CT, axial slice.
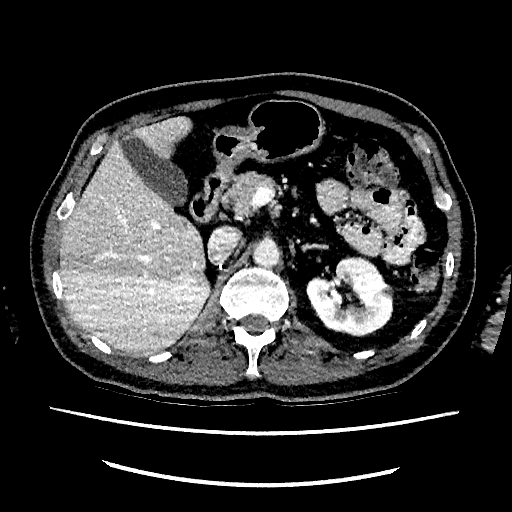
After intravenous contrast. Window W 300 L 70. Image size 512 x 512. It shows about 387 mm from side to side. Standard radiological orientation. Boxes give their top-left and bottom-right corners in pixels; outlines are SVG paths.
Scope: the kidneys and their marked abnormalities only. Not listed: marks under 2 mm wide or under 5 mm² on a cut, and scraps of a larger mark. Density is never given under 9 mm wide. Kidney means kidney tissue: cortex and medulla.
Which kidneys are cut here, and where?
The right kidney is absent. Left kidney tissue: outline M350 257L365 259L376 268L387 286L381 290V294L387 298L392 299V314L389 320L381 328L362 336H353L349 333L343 331H336L335 329L327 327L319 318L307 292L308 284L312 279L317 277L327 278L329 279L328 295L332 299L345 308L359 307L361 304V301L358 295L346 283L338 279L335 275L337 264L342 259Z.
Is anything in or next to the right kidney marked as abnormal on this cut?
No.
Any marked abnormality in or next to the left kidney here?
Yes. 10 x 10 mm abnormality of the left kidney, lateral part, at x1=379 y1=284 x2=395 y2=300; about 45 HU inside, lower than the kidney tissue beside it (about 225 HU).